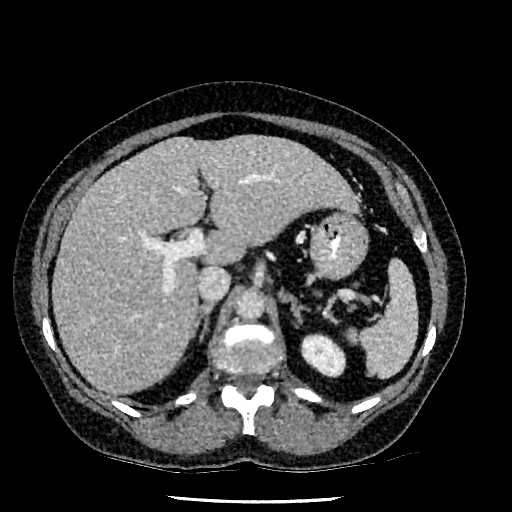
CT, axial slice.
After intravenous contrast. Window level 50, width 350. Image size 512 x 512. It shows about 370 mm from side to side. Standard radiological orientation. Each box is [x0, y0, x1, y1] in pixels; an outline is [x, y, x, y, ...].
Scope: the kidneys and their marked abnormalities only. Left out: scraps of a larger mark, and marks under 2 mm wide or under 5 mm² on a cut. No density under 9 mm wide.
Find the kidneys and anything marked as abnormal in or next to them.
The right kidney is not seen on this cut. Left kidney tissue: [300, 334, 347, 378]; the slice crosses its upper pole.
The left kidney shows no marked focal lesion here.